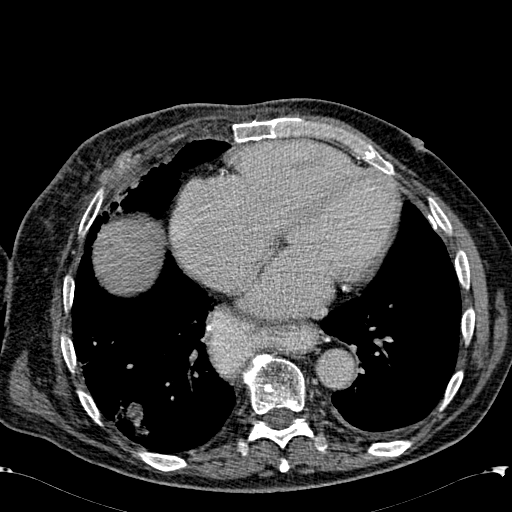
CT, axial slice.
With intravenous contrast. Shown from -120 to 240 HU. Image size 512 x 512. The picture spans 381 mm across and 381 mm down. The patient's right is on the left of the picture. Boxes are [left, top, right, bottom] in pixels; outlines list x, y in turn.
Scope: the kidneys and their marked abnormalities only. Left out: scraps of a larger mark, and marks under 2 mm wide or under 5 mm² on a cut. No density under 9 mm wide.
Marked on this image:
The slice lies above the level of the kidneys, by about 8 cm; no kidney tissue is cut.